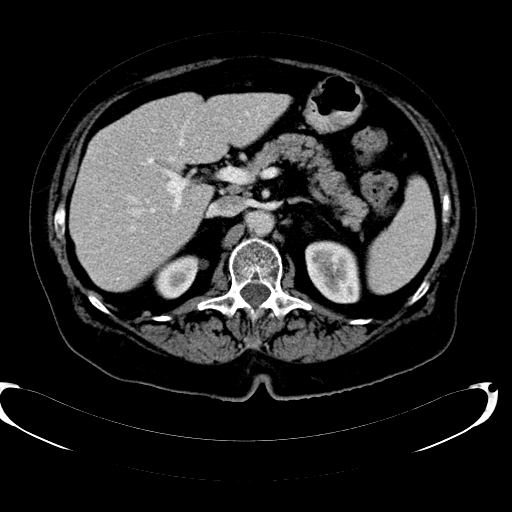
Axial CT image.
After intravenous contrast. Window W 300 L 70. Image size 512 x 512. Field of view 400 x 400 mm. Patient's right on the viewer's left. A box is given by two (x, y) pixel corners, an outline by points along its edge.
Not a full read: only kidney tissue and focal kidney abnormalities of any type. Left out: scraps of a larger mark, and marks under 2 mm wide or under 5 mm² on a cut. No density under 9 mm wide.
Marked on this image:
Right kidney tissue: outline (190, 256) (196, 257) (198, 261) (198, 270) (192, 284) (189, 286) (186, 292) (178, 297) (164, 297) (157, 291) (156, 275) (165, 266) (171, 264) (174, 261) (182, 259) (183, 257), cut through its upper pole. Left kidney tissue: outline (317, 242) (332, 242) (340, 244) (341, 246) (348, 248) (355, 256) (358, 282) (360, 283) (360, 297) (355, 303) (340, 304) (329, 300) (316, 288) (316, 286) (312, 282) (307, 269) (306, 248) (310, 244), cut through its upper pole.
- 10 x 9 mm abnormality of the right kidney, anteromedial part, at (196, 258)-(210, 271).
- Left renal abnormality, at (313, 258)-(318, 264); under 5 mm on this cut.